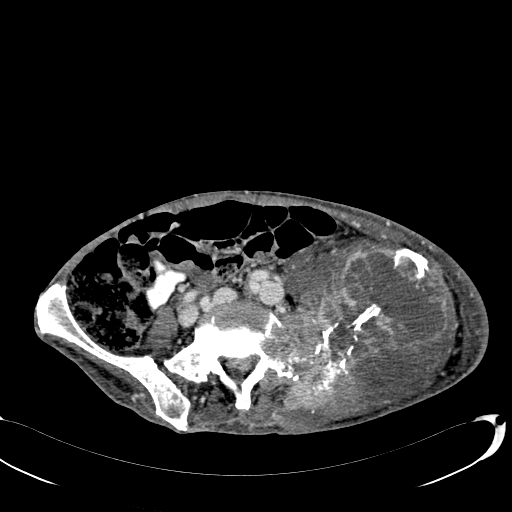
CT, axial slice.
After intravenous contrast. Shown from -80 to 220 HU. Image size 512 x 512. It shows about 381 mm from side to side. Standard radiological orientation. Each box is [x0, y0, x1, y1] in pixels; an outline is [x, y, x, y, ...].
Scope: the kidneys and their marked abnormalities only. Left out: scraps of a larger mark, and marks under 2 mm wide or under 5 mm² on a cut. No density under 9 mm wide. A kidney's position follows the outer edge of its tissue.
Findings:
The slice lies below the level of the kidney, by less than 3 cm; no kidney tissue is cut.